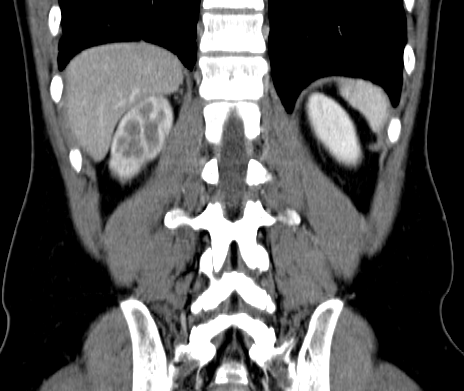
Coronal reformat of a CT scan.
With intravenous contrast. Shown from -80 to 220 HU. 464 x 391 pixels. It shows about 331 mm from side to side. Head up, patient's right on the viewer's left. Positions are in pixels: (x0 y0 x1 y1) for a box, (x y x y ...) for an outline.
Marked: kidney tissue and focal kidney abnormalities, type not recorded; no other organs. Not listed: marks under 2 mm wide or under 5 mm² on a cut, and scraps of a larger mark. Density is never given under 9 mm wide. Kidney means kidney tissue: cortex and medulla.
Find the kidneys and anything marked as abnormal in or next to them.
Right kidney tissue: (109 95 174 181). The left renal parenchyma is at (305 91 363 166).
No abnormality is recorded in either kidney on this cut.